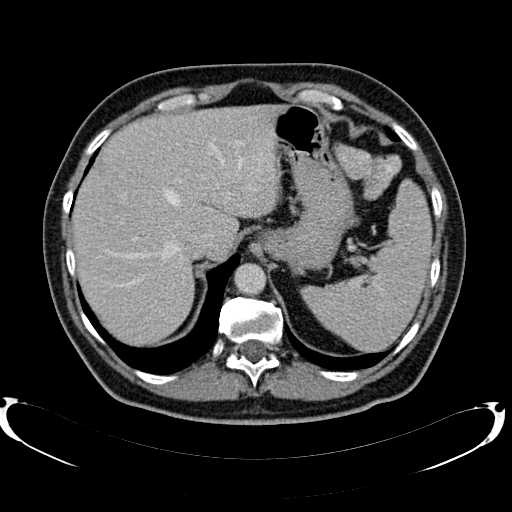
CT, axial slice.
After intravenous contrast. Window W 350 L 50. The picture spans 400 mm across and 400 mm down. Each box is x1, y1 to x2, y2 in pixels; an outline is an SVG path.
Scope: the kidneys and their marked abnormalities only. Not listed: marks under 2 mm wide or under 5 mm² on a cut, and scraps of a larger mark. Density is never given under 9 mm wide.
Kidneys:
No kidney is on this slice, which lies less than 3 cm above the level of the kidneys.